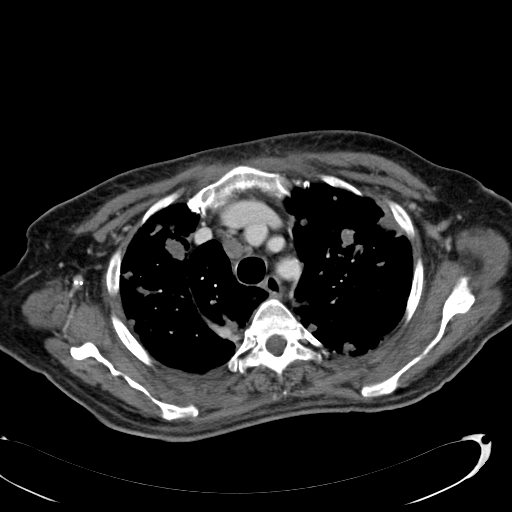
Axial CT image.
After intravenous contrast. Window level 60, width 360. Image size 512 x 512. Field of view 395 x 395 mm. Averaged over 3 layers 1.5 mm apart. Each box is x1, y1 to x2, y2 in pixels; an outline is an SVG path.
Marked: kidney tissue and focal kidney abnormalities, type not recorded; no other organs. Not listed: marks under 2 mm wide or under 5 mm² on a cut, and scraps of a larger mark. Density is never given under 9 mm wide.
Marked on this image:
No kidney is on this slice, which lies about 20 cm above the level of the kidneys.